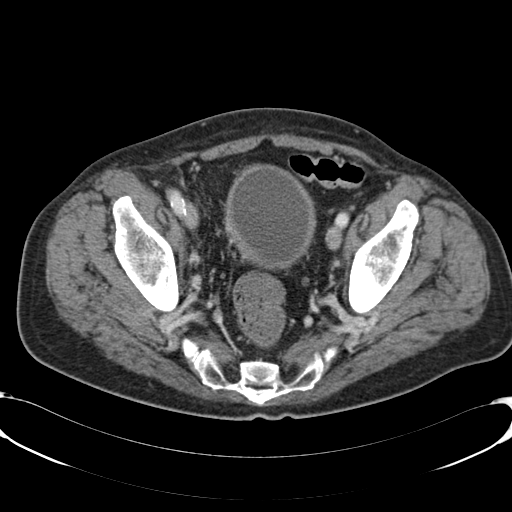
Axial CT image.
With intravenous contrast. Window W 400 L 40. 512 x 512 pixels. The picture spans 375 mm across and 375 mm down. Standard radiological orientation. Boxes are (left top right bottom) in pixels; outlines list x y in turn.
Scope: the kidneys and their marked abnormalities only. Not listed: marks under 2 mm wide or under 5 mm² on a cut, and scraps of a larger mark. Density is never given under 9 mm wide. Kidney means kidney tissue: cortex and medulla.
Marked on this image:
No kidney is on this slice, which lies roughly 13 cm below the level of the kidneys.